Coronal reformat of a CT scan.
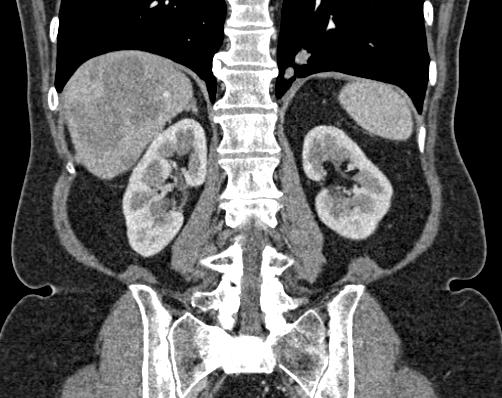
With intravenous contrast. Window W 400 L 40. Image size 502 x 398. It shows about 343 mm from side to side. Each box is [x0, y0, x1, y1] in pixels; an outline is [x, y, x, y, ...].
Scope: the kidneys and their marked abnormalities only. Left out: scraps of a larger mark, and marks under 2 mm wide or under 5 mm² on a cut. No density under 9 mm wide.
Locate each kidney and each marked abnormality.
Right kidney [121, 118, 209, 259]. Left kidney tissue: [300, 124, 394, 241].
No focal lesion is recorded in either kidney on this cut.